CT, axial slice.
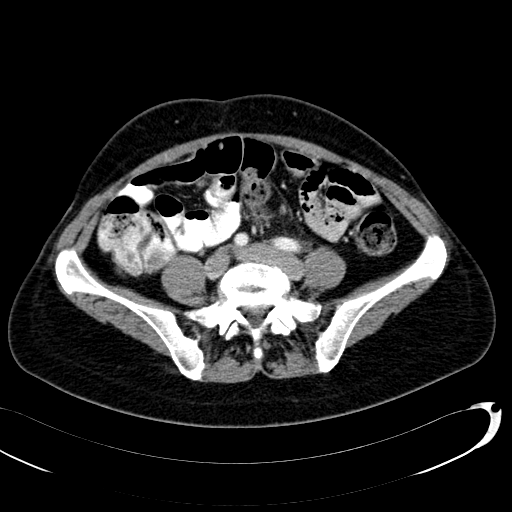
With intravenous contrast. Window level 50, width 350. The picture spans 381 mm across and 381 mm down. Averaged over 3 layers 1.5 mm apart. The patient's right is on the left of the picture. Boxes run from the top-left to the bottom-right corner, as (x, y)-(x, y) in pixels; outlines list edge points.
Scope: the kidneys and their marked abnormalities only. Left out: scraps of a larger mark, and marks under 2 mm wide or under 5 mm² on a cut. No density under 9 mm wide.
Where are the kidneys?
No kidney is on this slice, which lies roughly 5 cm below the level of the kidneys.
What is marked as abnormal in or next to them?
None.